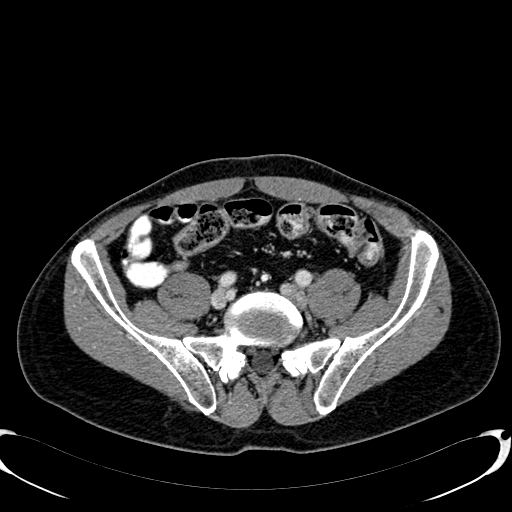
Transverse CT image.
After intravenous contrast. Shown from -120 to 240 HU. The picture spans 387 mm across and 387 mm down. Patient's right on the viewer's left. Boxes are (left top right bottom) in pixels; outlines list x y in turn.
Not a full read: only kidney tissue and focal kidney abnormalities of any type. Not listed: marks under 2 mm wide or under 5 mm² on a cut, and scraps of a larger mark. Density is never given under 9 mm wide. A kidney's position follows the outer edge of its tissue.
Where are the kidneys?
No kidney is on this slice, which lies roughly 11 cm below the level of the kidney.
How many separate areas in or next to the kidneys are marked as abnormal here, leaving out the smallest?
None.